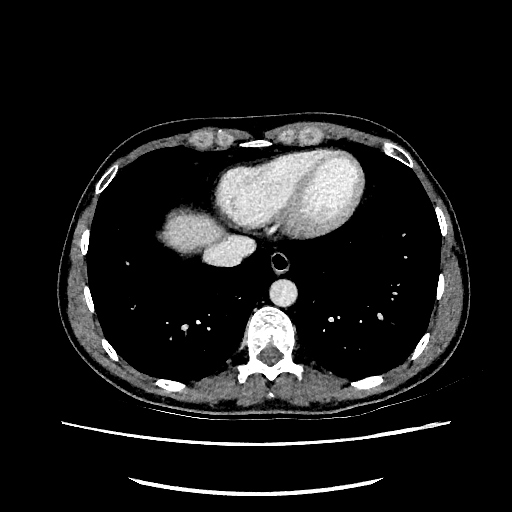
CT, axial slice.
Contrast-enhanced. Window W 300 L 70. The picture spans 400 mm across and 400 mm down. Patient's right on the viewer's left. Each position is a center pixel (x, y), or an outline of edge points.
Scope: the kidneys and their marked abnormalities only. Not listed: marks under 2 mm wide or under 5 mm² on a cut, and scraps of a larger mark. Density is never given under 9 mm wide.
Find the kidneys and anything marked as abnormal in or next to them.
No kidney is on this slice, which lies about 7 cm above the level of the kidneys.